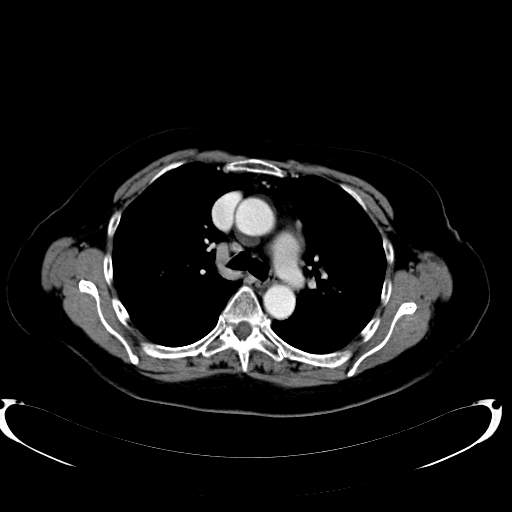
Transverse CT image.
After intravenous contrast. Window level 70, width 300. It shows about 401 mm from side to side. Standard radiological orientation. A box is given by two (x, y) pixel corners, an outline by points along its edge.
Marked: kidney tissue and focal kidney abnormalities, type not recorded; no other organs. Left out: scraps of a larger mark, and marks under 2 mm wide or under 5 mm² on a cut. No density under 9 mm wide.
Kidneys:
No kidney is on this slice, which lies about 16 cm above the level of the kidneys.